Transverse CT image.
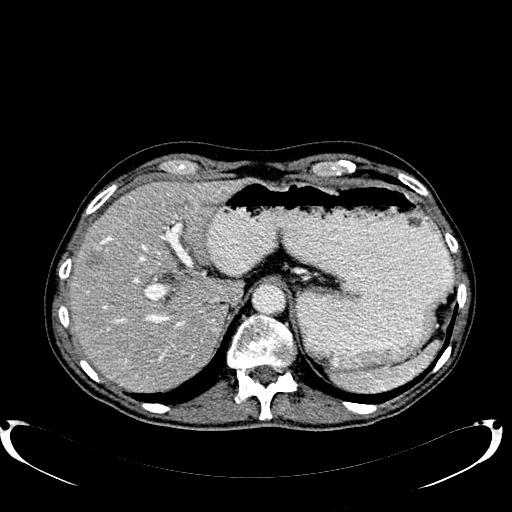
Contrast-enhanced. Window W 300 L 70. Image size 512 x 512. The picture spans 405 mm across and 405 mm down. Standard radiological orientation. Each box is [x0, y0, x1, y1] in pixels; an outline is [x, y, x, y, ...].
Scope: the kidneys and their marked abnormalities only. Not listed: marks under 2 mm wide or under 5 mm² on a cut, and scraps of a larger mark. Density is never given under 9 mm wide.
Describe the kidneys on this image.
This slice is roughly 4 cm above the level of the kidney and shows no kidney.